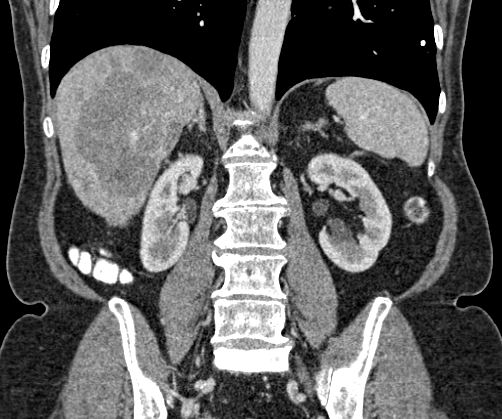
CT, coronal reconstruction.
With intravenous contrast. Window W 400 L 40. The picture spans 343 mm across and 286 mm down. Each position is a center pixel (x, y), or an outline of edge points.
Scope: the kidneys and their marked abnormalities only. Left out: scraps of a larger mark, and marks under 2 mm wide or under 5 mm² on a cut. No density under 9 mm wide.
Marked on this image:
Right kidney tissue: outline (189, 154) (197, 154) (200, 157) (202, 163) (202, 174) (192, 175) (188, 172) (184, 172) (177, 179) (177, 202) (180, 207) (177, 210) (177, 215) (178, 219) (181, 222) (186, 223) (190, 229) (188, 242) (175, 262) (169, 268) (161, 272) (149, 272) (146, 270) (141, 260) (140, 245) (141, 237) (143, 234) (144, 217) (146, 214) (150, 194) (162, 173) (167, 169) (168, 164) (177, 161). Left kidney tissue: outline (324, 154) (339, 155) (365, 168) (382, 195) (391, 214) (392, 226) (385, 247) (378, 255) (376, 261) (371, 267) (362, 272) (348, 272) (341, 268) (328, 258) (319, 244) (319, 235) (322, 229) (326, 230) (328, 236) (334, 241) (343, 243) (357, 243) (359, 241) (357, 238) (358, 233) (364, 225) (365, 221) (365, 215) (361, 210) (360, 201) (356, 197) (350, 195) (341, 188) (331, 183) (316, 183) (309, 176) (312, 159).
No focal abnormality is marked in either kidney on this image.